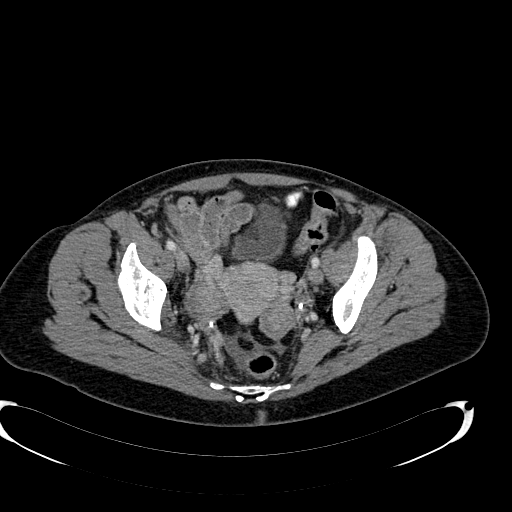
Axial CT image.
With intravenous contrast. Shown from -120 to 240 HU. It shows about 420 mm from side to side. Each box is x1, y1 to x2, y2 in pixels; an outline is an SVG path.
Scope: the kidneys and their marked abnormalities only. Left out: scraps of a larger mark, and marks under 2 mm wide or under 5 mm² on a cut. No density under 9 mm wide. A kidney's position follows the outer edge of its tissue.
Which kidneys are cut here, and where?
No kidney is on this slice, which lies about 14 cm below the level of the kidneys.
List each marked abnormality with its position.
None.